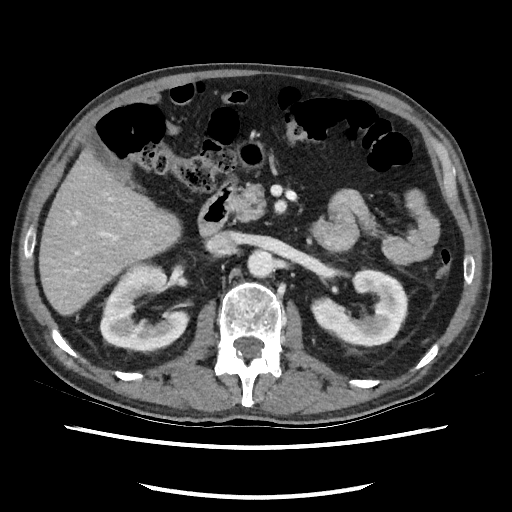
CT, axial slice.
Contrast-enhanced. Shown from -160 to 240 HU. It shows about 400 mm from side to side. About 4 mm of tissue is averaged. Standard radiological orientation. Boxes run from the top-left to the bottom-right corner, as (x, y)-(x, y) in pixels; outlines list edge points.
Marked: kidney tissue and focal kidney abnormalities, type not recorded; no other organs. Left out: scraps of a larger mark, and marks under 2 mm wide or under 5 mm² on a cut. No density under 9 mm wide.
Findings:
Right kidney tissue: outline (136, 266) (146, 266) (147, 268) (151, 269) (160, 269) (165, 274) (166, 280) (164, 288) (147, 291) (134, 299) (134, 311) (131, 316) (135, 324) (156, 324) (165, 318) (165, 314) (169, 314) (170, 312) (186, 311) (189, 316) (186, 329) (177, 339) (174, 340) (172, 343) (167, 344) (165, 347) (159, 349) (152, 349) (151, 351) (141, 351) (141, 349) (127, 349) (120, 347) (117, 344) (110, 344) (104, 338) (104, 335) (101, 332) (101, 321) (102, 317) (104, 316) (106, 300) (113, 292) (114, 288) (118, 284) (120, 279) (123, 277) (123, 275) (126, 274) (129, 270) (135, 268), at the level of its middle third. Left kidney tissue: outline (365, 269) (380, 271) (381, 273) (392, 276) (393, 278) (398, 280) (399, 283) (402, 285) (404, 293) (407, 297) (406, 316) (404, 317) (402, 324) (399, 327) (396, 337) (391, 339) (387, 343) (380, 344) (379, 346) (360, 346) (359, 344) (351, 344) (346, 342) (345, 340) (340, 339) (336, 334) (330, 332) (329, 330) (326, 330) (317, 323) (314, 313) (312, 312) (312, 303) (315, 300) (318, 300) (319, 298) (325, 298) (326, 300) (332, 301) (345, 314) (352, 317) (354, 320) (364, 320) (373, 316) (375, 313) (375, 305) (379, 301) (378, 295) (369, 292) (360, 293) (356, 291) (355, 285) (353, 284) (353, 276) (358, 271), cut through its middle third.